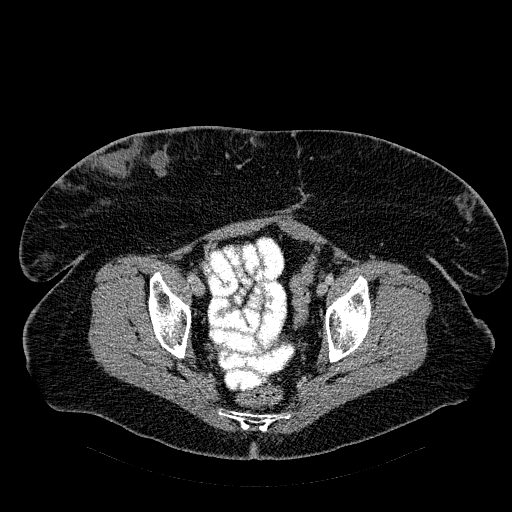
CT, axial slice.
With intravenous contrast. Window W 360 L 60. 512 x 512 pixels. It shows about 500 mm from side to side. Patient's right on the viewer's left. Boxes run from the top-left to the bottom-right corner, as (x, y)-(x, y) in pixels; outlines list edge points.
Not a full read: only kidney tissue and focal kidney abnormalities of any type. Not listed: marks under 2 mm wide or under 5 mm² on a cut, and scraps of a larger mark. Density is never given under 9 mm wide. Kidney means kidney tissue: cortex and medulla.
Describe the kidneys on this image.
This slice is about 17 cm below the level of the kidneys and shows no kidney.